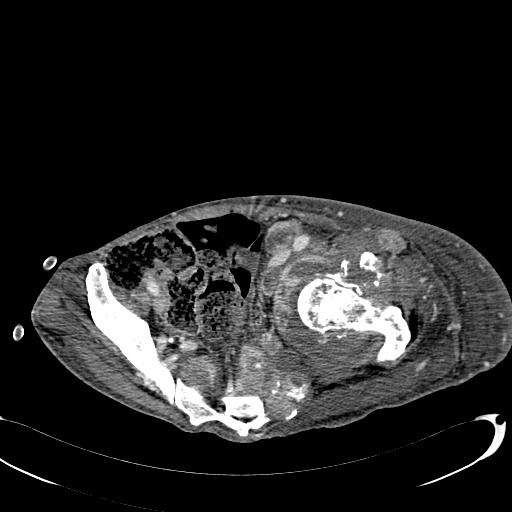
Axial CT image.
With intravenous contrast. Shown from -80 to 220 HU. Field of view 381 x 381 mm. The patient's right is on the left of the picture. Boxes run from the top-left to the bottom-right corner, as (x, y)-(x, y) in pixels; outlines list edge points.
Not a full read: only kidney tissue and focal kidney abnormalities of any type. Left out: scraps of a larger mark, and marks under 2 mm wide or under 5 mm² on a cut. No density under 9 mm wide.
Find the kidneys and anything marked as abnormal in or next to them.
The slice lies below the level of the kidney, by about 8 cm; no kidney tissue is cut.